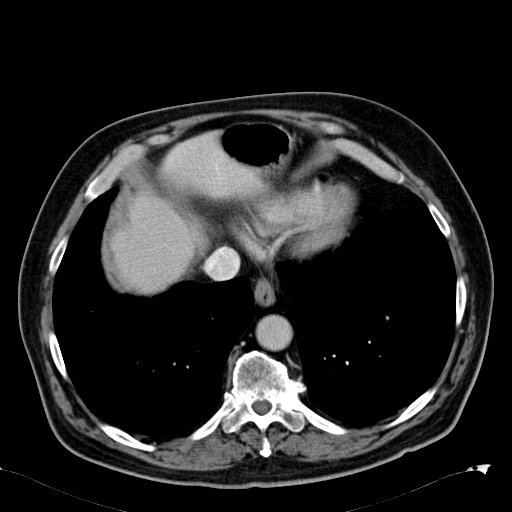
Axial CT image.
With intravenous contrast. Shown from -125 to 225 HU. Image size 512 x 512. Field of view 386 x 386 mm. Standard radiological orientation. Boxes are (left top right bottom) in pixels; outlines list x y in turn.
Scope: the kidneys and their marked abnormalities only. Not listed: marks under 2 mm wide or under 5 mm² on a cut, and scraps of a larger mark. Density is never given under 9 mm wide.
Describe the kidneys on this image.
No kidney is on this slice, which lies roughly 8 cm above the level of the kidney.